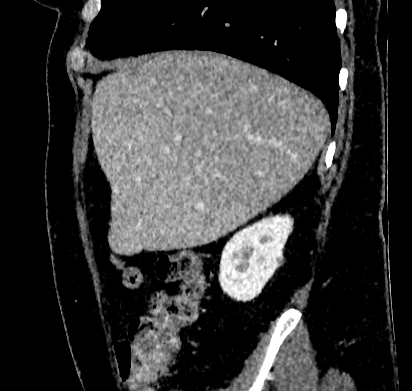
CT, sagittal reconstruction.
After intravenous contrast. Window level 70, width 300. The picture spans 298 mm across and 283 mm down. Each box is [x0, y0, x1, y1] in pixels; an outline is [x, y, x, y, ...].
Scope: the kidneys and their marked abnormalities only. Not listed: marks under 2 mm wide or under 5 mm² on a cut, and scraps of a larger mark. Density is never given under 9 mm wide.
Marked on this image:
Right kidney tissue: outline [280, 217, 286, 219, 291, 225, 291, 229, 285, 242, 284, 258, 279, 268, 270, 275, 255, 296, 250, 300, 241, 301, 232, 297, 223, 289, 218, 281, 219, 269, 228, 243, 236, 235, 246, 230, 251, 225, 263, 219].
No focal abnormality is recorded in the right kidney on this cut.